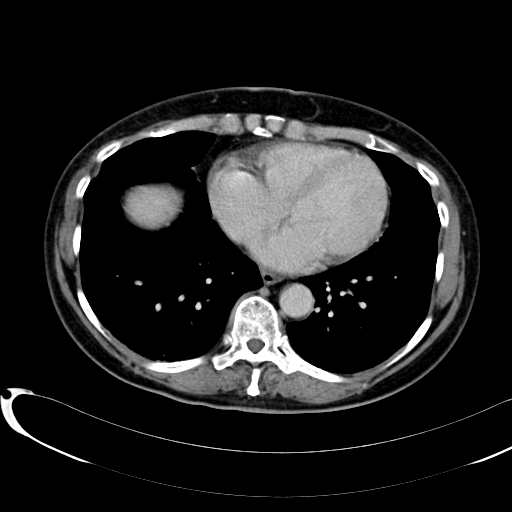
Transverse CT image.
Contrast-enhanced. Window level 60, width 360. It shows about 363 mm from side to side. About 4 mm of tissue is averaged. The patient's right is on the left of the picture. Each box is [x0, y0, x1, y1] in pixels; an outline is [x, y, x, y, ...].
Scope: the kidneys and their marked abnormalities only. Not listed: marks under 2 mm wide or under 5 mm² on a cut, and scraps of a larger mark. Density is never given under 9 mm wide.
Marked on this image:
The slice lies above the level of the kidneys, by about 8 cm; no kidney tissue is cut.